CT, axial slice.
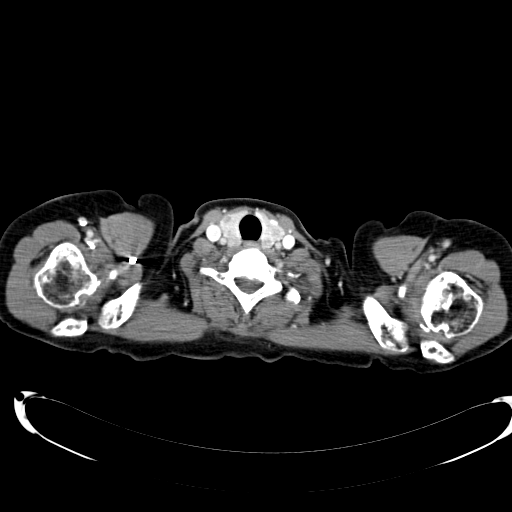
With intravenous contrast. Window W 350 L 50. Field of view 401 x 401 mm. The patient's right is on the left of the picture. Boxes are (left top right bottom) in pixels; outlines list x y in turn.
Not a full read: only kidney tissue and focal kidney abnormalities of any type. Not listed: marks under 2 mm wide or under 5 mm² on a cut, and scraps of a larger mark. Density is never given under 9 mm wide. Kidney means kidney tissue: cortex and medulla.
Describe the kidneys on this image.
This slice is roughly 30 cm above the level of the kidneys and shows no kidney.